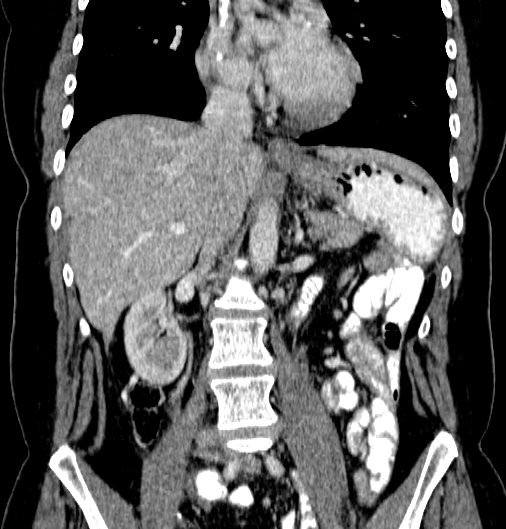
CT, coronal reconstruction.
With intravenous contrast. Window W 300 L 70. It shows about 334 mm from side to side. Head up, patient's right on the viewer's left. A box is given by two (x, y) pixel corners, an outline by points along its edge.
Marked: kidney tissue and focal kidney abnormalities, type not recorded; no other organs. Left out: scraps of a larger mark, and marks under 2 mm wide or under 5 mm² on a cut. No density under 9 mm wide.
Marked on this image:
Right kidney tissue: (122, 289)-(189, 391). The left kidney is not seen on this cut.
No lesion is recorded in the right kidney on this cut.